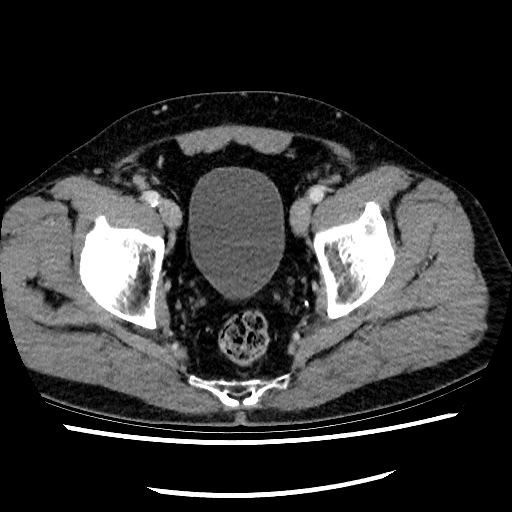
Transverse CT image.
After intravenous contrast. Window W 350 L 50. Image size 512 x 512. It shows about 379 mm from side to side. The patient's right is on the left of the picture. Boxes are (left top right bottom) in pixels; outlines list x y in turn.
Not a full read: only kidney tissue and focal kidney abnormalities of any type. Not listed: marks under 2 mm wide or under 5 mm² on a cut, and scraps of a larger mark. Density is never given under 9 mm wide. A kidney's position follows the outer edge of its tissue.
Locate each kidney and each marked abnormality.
This slice is about 16 cm below the level of the kidneys and shows no kidney.